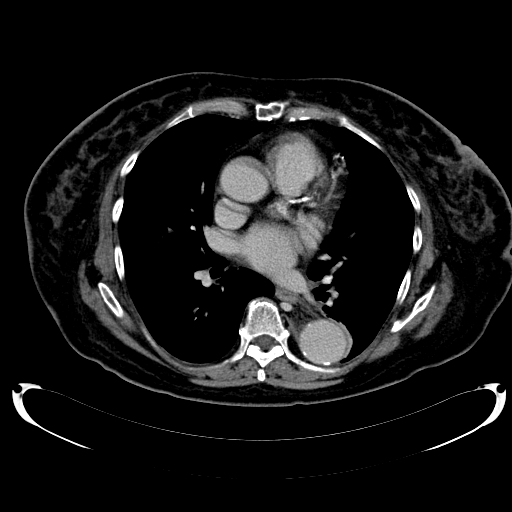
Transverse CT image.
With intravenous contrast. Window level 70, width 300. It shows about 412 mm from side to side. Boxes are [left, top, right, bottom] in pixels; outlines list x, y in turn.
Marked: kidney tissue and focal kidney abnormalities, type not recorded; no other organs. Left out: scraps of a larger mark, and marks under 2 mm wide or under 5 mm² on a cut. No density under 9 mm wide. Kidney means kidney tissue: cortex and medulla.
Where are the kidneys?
The slice lies above the level of the kidneys, by roughly 12 cm; no kidney tissue is cut.
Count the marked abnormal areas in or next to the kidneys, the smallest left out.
None.